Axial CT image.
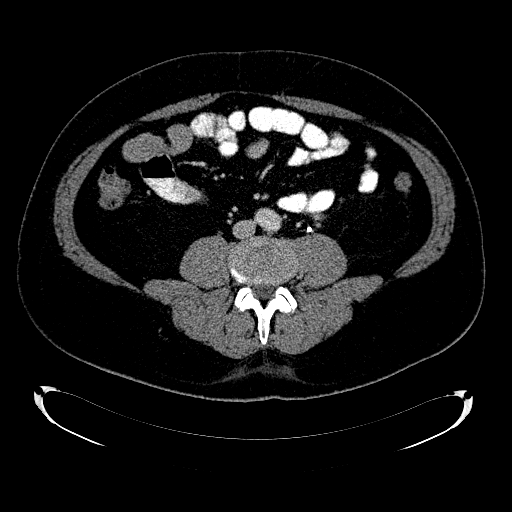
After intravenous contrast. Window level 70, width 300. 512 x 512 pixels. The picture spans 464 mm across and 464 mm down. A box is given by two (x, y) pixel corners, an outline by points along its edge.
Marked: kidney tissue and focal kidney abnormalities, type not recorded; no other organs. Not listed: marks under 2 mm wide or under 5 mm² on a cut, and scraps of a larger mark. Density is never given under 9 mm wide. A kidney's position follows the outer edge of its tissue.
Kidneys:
No kidney is on this slice, which lies less than 3 cm below the level of the kidneys.